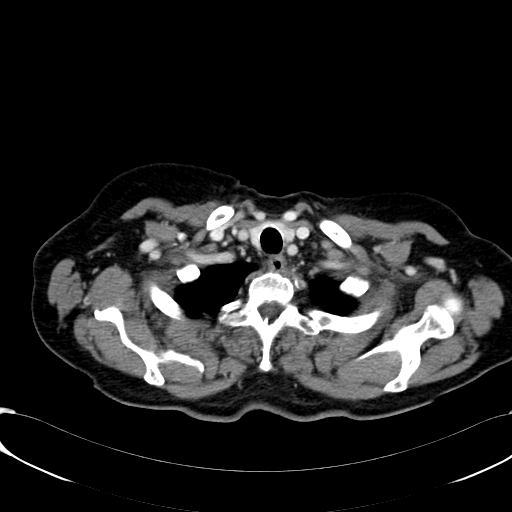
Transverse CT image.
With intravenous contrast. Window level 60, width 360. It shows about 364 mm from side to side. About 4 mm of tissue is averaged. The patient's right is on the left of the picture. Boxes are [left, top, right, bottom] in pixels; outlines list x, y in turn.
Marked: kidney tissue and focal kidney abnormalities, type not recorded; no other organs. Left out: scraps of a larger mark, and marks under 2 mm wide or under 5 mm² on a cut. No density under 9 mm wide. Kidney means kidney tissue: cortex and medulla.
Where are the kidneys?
The slice lies above the level of the kidneys, by roughly 27 cm; no kidney tissue is cut.
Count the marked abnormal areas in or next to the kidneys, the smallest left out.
None.